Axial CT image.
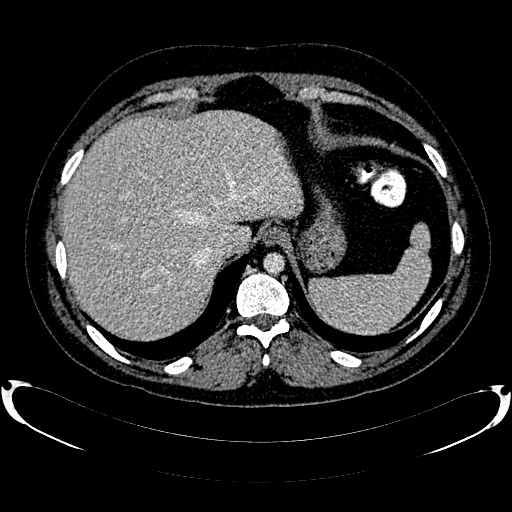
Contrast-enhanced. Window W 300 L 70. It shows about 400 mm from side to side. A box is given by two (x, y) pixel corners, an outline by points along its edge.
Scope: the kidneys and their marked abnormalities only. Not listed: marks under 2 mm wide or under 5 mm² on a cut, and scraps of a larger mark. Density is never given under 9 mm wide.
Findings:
No kidney is on this slice, which lies about 6 cm above the level of the kidneys.